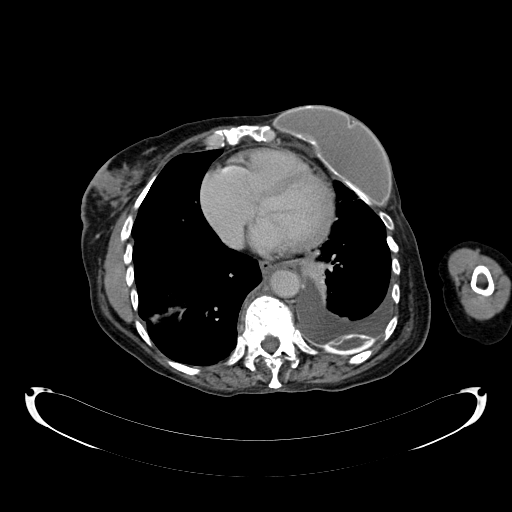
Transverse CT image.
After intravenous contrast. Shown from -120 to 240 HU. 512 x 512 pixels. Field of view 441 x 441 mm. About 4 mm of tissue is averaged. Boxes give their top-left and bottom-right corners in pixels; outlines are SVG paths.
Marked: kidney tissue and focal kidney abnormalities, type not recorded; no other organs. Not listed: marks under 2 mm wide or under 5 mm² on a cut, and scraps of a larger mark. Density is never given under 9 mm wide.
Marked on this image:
The slice lies above the level of the kidneys, by about 5 cm; no kidney tissue is cut.